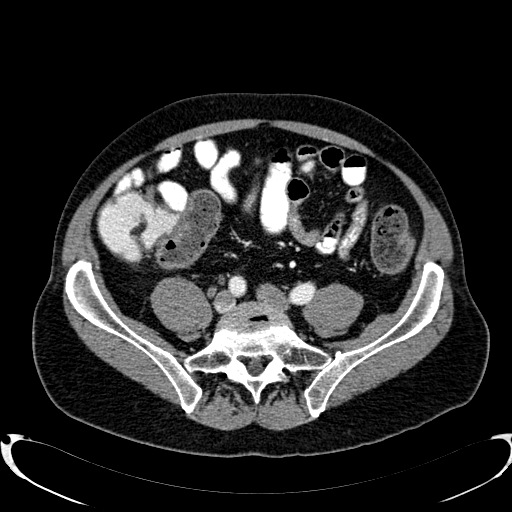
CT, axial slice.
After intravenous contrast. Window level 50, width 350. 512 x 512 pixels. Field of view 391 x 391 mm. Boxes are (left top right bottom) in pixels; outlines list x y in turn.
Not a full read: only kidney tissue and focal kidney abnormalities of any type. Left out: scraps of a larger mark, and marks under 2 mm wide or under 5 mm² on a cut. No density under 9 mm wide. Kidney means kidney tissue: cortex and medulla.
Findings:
The slice lies below the level of the kidney, by roughly 5 cm; no kidney tissue is cut.